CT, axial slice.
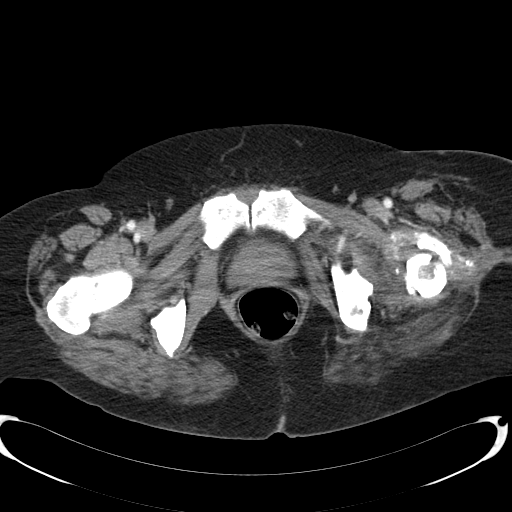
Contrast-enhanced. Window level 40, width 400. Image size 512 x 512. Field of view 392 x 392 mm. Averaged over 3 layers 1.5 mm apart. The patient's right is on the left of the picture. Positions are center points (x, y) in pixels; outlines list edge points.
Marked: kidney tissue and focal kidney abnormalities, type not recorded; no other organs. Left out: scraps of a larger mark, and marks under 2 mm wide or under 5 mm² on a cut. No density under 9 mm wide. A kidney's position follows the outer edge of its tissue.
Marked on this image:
The slice lies below the level of the kidneys, by roughly 21 cm; no kidney tissue is cut.